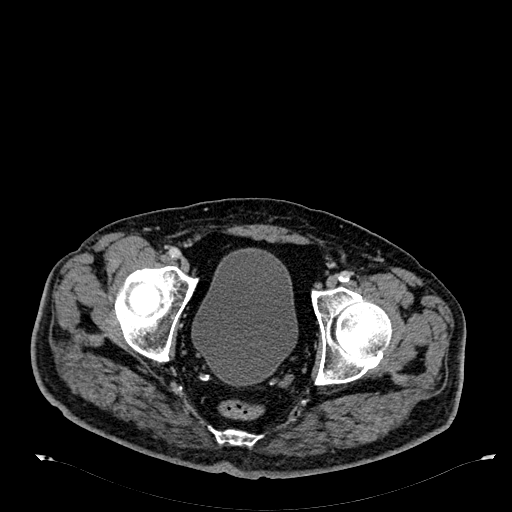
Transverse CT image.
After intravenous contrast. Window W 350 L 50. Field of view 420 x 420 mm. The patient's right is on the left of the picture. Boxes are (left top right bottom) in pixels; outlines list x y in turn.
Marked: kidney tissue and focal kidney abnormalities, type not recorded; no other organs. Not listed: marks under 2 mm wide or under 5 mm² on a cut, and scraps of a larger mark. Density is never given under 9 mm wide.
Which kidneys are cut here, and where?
No kidney is on this slice, which lies roughly 18 cm below the level of the kidneys.
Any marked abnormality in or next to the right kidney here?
No.
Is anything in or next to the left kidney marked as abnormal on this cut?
No.